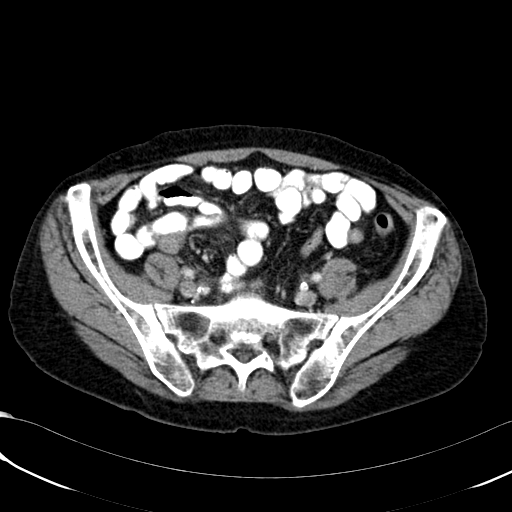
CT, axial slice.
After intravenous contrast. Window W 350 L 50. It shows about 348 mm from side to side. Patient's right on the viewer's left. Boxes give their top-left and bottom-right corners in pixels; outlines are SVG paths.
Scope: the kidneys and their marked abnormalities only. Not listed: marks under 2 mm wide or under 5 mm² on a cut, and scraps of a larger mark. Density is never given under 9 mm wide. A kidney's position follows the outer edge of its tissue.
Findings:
This slice is roughly 7 cm below the level of the kidneys and shows no kidney.